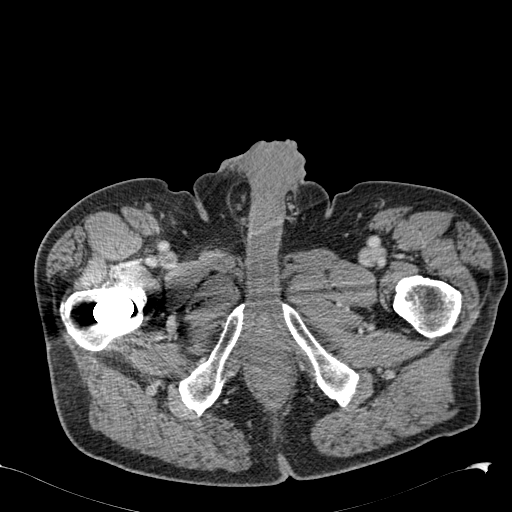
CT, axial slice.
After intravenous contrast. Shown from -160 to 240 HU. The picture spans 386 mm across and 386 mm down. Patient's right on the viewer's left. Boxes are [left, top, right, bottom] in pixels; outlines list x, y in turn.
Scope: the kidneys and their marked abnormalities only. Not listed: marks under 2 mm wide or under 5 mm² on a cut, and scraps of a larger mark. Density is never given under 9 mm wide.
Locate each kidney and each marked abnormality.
This slice is roughly 19 cm below the level of the kidney and shows no kidney.